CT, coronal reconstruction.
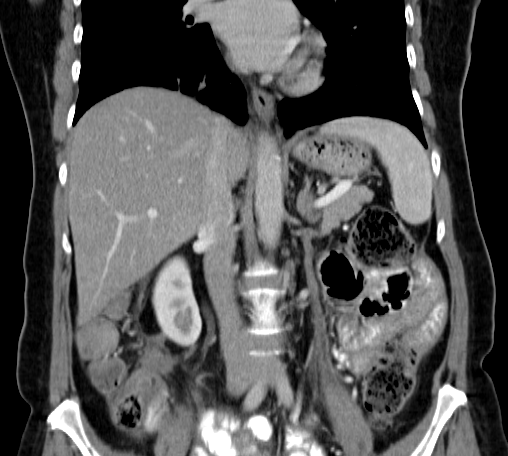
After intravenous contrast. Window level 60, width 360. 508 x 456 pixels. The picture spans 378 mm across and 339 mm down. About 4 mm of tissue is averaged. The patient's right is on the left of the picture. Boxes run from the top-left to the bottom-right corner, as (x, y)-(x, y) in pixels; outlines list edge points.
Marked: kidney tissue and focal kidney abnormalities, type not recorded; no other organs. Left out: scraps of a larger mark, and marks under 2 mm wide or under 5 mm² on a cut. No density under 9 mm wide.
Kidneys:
The right renal parenchyma is at (151, 254)-(204, 350). The left kidney is not seen on this cut.
No focal abnormality is marked in the right kidney on this image.